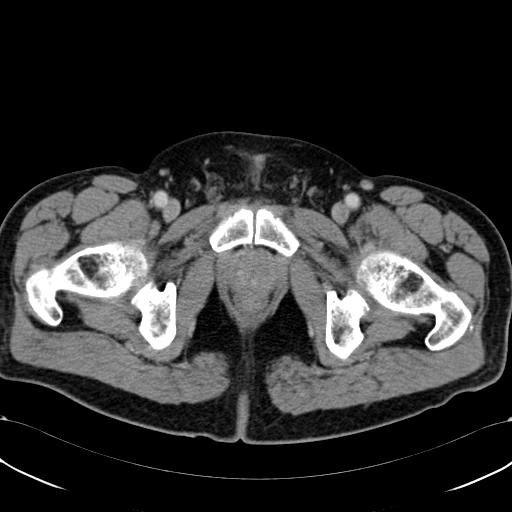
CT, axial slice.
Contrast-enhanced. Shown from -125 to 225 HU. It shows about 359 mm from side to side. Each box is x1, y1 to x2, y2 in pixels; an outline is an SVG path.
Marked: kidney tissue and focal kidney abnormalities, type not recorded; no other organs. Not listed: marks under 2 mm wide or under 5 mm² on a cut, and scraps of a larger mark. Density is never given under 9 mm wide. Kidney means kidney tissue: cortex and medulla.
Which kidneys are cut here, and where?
No kidney is on this slice, which lies roughly 18 cm below the level of the kidneys.
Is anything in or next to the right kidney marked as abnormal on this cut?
No.
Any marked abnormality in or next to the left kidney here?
No.